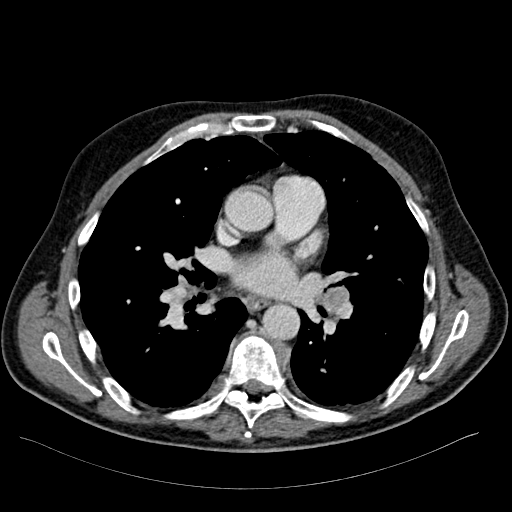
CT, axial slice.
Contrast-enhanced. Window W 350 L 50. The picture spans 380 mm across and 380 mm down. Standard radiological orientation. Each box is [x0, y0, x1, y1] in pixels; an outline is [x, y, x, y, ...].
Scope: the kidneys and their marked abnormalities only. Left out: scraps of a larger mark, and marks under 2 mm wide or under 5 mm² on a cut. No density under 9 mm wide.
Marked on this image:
This slice is about 14 cm above the level of the kidneys and shows no kidney.